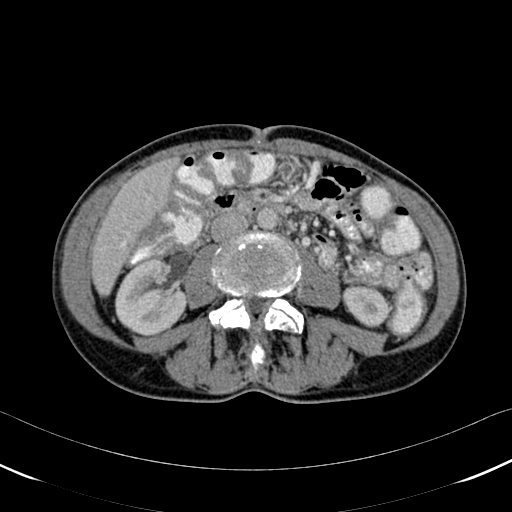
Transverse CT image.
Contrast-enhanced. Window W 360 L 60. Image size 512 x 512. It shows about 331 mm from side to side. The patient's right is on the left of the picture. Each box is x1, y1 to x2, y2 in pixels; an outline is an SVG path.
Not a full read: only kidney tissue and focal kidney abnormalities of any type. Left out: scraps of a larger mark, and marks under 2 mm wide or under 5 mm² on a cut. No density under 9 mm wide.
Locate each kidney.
Right kidney tissue: outline M151 260H162L167 265L170 266V272L166 280H162L161 282L156 283L152 287L154 289H161L162 294L164 297L169 292H174L178 288L181 289L184 298L186 299V306L184 307L183 314L179 318L178 322L174 323L169 329H163L159 333L141 334L136 333L132 329L125 326L116 316V295L118 294L119 288L121 287V283L124 281L125 275L133 268V266Z; the slice crosses its mid portion. Left kidney tissue: outline M353 286H360L361 288L376 289L384 295L385 301L387 302L388 306V316L387 319L381 325H364L348 311L345 303L343 302V292L346 288H352Z; the slice crosses its lower pole.
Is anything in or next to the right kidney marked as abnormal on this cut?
No. No focal abnormality is recorded in the right kidney on this cut.
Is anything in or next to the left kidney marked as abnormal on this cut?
No. The left kidney shows no marked focal abnormality here.